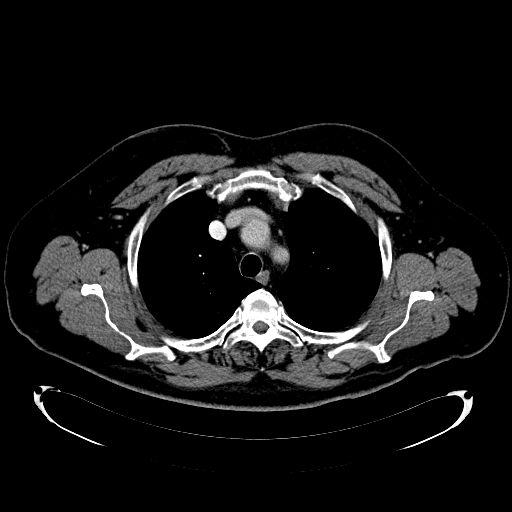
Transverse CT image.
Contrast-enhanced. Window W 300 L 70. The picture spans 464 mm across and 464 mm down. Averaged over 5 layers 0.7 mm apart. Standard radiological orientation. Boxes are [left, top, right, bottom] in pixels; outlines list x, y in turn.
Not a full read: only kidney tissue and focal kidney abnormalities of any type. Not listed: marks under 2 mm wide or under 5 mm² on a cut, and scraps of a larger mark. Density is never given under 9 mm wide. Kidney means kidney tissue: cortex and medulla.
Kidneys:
The slice lies above the level of the kidneys, by about 23 cm; no kidney tissue is cut.